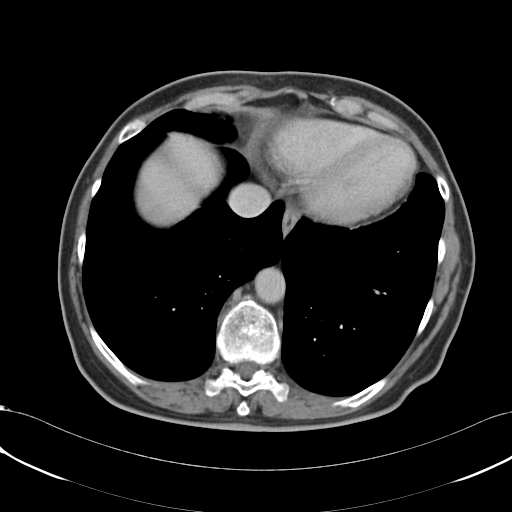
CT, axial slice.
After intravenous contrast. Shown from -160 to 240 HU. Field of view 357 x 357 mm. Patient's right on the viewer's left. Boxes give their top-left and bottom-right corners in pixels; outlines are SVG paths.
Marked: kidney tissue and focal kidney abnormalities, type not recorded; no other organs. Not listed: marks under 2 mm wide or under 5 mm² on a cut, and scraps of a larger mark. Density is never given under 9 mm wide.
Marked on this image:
No kidney is on this slice, which lies about 8 cm above the level of the kidneys.